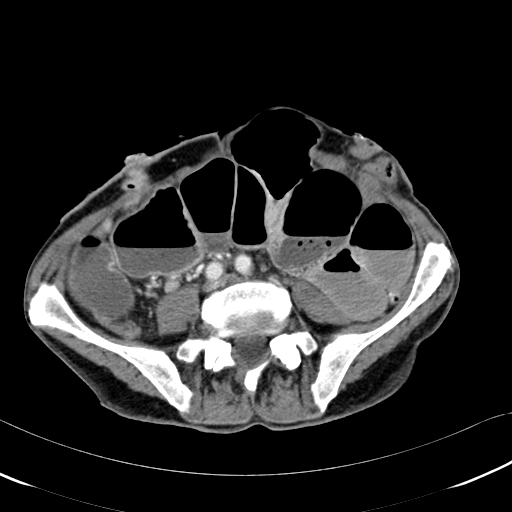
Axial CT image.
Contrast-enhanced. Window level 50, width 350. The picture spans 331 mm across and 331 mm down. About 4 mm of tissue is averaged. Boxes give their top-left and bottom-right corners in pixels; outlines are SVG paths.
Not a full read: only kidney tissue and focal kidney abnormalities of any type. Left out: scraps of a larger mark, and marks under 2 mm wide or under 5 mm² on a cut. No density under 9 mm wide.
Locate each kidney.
No kidney is on this slice, which lies roughly 8 cm below the level of the kidneys.
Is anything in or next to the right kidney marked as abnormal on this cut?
No.
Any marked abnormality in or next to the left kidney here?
No.